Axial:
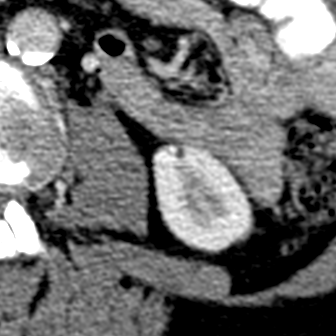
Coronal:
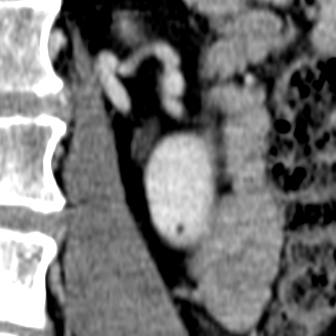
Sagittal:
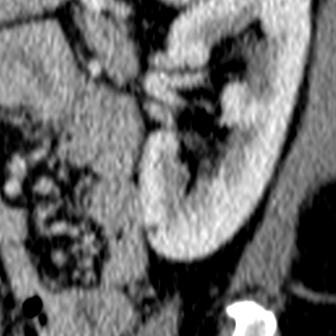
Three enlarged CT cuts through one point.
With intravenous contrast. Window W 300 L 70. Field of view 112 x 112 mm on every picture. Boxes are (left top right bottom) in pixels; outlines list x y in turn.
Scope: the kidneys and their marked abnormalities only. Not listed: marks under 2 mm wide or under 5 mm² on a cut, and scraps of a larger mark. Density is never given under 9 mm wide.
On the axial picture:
The left renal parenchyma is at (150 141 255 259), at the level of its lower third.
Focal lesion of the left kidney, at (173 144 185 160); smaller than 5 mm in this plane.
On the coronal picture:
Left kidney tissue: (140 129 219 248).
- Focal lesion of the left kidney, at (173 222 185 236); smaller than 5 mm in this plane.
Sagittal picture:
Left kidney tissue: (136 0 316 265) (cut off by the picture's edge).
- Left renal focal lesion, at (145 222 160 237); smaller than 5 mm in this plane.
Axial (173 144 185 160), coronal (173 222 185 236) and sagittal (145 222 160 237) show the same focal lesion: left kidney, anterior lower third, axial size under 5 mm.